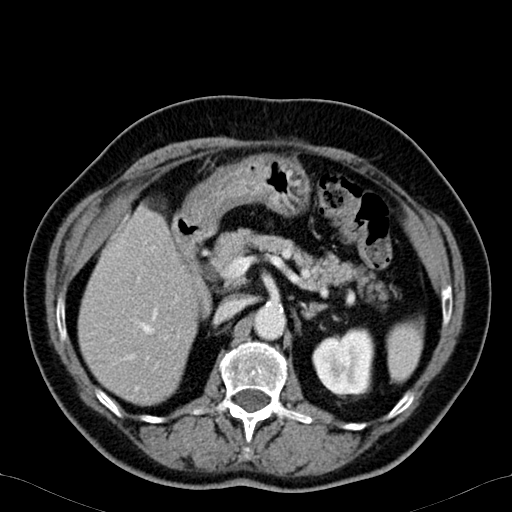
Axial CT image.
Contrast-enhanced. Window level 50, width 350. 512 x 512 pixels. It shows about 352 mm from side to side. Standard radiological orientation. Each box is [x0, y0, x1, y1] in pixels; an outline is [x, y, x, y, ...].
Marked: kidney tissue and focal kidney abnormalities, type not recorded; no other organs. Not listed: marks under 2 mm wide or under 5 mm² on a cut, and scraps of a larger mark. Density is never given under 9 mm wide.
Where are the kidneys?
The right kidney is not seen on this cut. The left renal parenchyma is at [310, 327, 376, 397], at the level of its upper third.
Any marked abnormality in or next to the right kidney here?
No.
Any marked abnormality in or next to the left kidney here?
None to list on this cut.